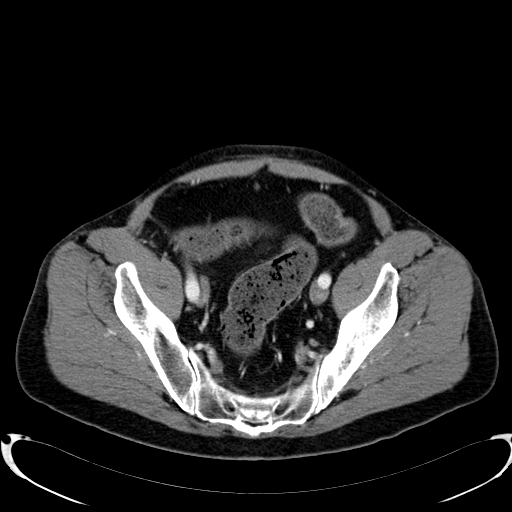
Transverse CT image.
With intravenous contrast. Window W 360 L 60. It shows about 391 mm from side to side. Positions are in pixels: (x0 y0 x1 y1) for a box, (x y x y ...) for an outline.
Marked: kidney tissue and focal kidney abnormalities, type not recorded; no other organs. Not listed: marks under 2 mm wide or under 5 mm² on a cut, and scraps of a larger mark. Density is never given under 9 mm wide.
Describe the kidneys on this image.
The slice lies below the level of the kidney, by roughly 11 cm; no kidney tissue is cut.